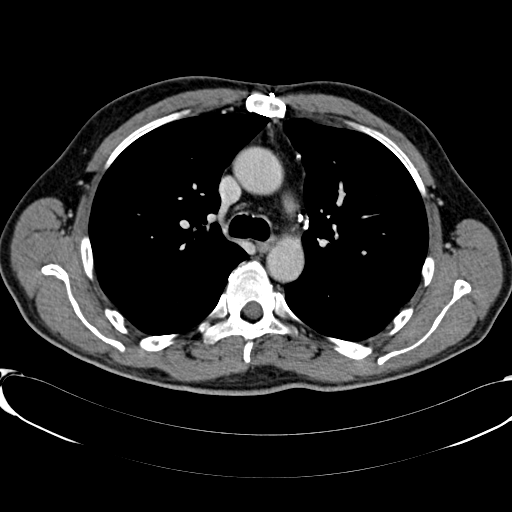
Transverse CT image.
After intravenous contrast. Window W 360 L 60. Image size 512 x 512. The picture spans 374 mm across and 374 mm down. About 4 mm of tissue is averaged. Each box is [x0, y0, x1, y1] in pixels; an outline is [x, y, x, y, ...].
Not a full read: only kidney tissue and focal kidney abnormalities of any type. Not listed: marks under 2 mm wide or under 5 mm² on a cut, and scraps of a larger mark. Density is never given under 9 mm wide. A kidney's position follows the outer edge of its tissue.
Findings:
The slice lies above the level of the kidneys, by roughly 16 cm; no kidney tissue is cut.